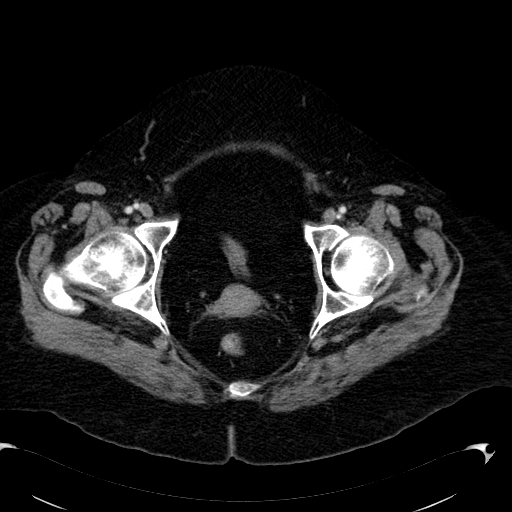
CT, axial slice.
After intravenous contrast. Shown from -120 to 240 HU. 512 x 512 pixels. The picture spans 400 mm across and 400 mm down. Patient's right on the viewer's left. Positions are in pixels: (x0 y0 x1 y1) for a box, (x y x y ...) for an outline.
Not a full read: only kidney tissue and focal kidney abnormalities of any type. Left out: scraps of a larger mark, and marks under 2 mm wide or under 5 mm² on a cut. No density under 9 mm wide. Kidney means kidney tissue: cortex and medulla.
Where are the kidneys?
No kidney is on this slice, which lies about 17 cm below the level of the kidneys.
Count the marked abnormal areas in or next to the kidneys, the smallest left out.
None.